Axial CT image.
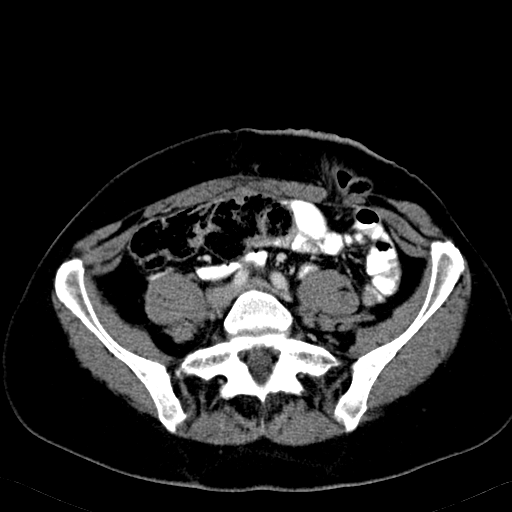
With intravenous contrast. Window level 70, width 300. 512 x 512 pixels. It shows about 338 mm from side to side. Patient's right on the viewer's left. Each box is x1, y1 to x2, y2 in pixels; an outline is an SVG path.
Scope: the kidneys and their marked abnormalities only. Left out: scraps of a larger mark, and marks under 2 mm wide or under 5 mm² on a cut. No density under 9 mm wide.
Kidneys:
The slice lies below the level of the kidneys, by about 5 cm; no kidney tissue is cut.